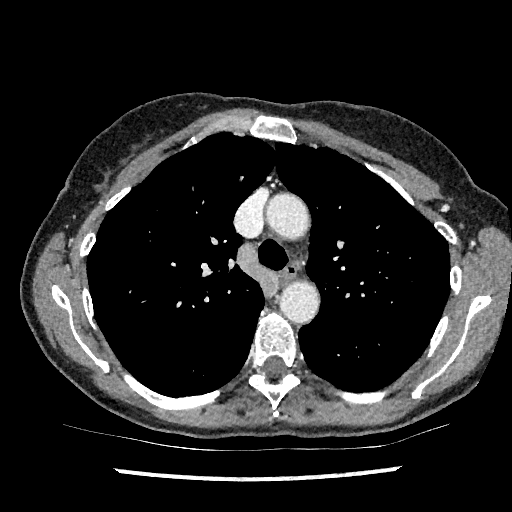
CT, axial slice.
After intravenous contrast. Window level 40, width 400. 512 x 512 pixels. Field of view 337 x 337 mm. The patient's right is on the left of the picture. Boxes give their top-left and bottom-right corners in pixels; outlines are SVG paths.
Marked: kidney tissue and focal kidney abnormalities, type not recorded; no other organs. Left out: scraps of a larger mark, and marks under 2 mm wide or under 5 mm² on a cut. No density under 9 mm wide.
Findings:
The slice lies above the level of the kidneys, by roughly 19 cm; no kidney tissue is cut.